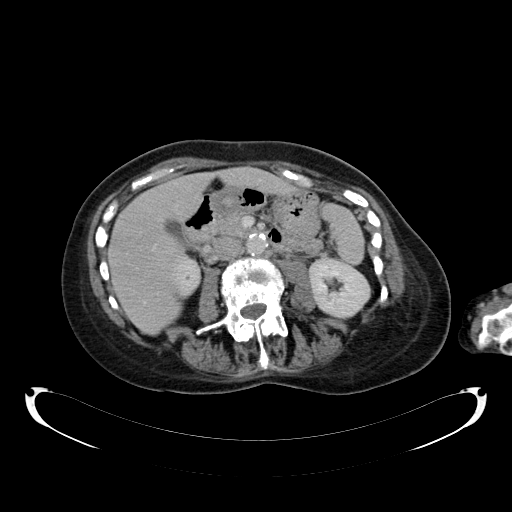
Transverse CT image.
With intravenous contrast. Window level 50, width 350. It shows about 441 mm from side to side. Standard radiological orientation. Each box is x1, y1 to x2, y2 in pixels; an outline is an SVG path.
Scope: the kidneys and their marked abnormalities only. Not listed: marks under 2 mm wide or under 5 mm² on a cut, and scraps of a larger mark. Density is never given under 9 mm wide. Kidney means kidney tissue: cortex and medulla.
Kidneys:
Right kidney x1=170 y1=254 x2=203 y2=300. The left renal parenchyma is at x1=307 y1=256 x2=372 y2=321.
Focal abnormality of the right kidney, at x1=185 y1=275 x2=190 y2=281; under 5 mm on this cut. Focal abnormality of the left kidney, at x1=326 y1=297 x2=332 y2=303; smaller than 5 mm in this plane.
Summary: two marked focal abnormalities.